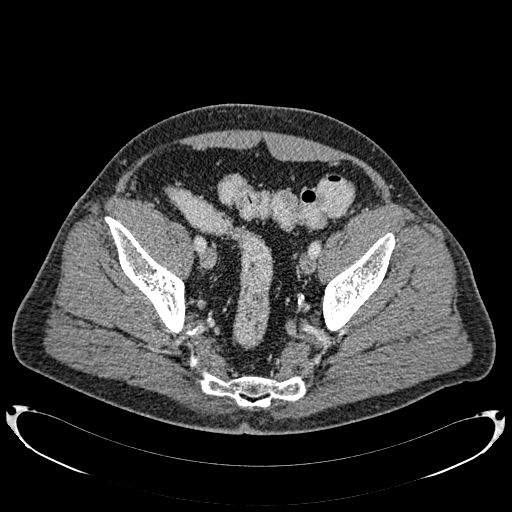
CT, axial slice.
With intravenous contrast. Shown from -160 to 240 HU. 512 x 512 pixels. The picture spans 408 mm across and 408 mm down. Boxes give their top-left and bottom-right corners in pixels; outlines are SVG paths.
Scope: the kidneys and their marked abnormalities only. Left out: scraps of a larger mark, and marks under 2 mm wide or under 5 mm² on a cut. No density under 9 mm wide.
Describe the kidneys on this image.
This slice is roughly 9 cm below the level of the kidneys and shows no kidney.